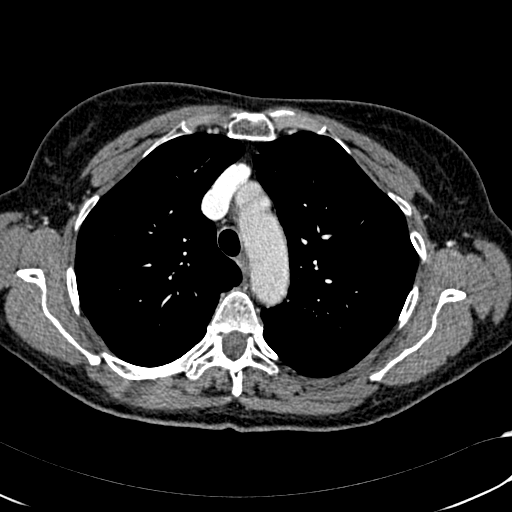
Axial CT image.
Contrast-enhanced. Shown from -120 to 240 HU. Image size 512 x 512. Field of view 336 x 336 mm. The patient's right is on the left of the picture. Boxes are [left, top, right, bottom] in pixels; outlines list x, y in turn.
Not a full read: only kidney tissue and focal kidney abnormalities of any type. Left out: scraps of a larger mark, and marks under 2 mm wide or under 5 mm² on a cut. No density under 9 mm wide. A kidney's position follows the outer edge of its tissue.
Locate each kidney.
The slice lies above the level of the kidneys, by roughly 19 cm; no kidney tissue is cut.
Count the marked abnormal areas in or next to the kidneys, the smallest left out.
None.